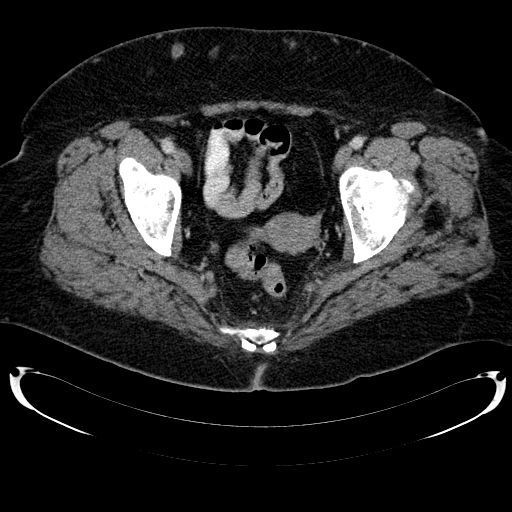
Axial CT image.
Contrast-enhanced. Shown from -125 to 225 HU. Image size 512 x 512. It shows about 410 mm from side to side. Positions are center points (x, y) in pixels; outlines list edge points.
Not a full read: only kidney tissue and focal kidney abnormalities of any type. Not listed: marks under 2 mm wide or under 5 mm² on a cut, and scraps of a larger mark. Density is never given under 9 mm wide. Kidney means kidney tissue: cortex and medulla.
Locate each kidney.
No kidney is on this slice, which lies about 13 cm below the level of the kidney.
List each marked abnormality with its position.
None.